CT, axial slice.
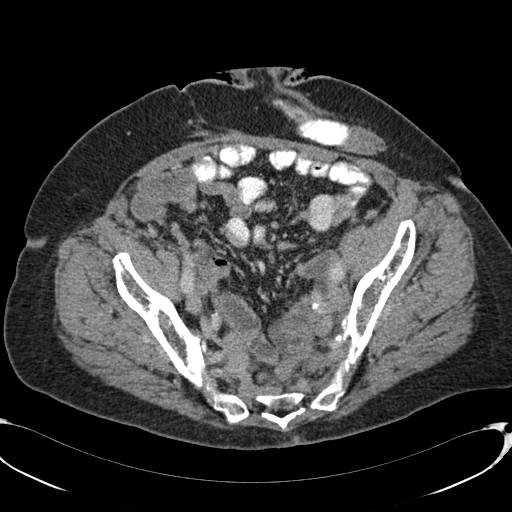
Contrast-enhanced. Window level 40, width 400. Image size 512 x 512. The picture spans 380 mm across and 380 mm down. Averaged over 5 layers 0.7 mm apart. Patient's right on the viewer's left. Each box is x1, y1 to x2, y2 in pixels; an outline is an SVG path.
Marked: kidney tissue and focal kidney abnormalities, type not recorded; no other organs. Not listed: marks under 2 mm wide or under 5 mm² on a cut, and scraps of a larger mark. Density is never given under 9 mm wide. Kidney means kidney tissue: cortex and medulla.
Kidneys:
The slice lies below the level of the kidneys, by about 7 cm; no kidney tissue is cut.